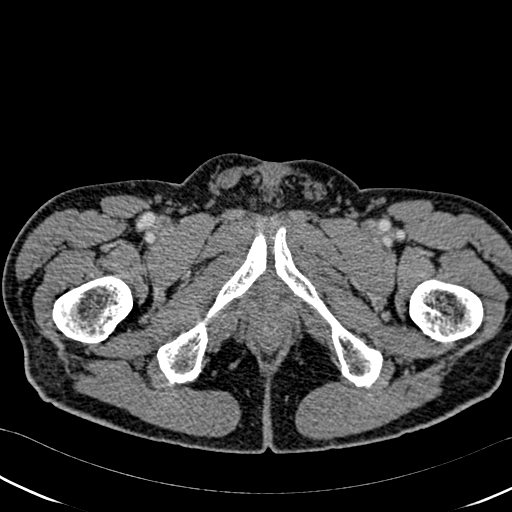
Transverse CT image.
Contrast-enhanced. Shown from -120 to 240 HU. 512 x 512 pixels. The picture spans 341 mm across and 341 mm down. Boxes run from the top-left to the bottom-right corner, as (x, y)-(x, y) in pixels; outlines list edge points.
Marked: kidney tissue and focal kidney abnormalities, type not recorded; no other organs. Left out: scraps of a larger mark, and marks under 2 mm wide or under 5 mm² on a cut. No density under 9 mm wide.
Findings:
This slice is roughly 23 cm below the level of the kidneys and shows no kidney.